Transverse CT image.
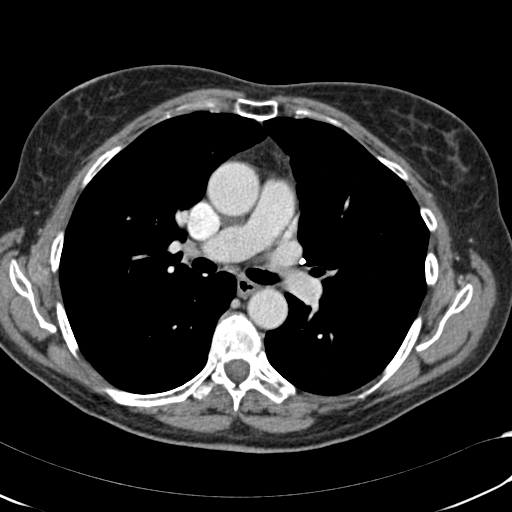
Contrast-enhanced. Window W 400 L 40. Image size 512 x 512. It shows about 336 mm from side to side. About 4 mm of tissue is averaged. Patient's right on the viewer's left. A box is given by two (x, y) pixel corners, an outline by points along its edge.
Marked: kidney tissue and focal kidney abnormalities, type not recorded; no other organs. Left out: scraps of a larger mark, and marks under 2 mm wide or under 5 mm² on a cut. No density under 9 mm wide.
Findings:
This slice is roughly 15 cm above the level of the kidneys and shows no kidney.